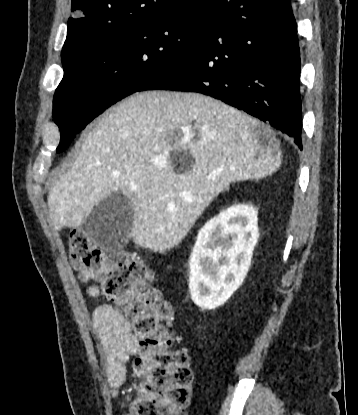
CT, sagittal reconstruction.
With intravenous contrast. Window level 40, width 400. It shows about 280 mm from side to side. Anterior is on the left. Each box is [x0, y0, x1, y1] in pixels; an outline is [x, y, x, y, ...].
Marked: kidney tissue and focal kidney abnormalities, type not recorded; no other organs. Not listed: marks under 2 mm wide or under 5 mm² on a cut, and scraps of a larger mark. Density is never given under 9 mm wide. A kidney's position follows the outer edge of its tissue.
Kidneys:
Right kidney tissue: outline [236, 204, 250, 204, 258, 209, 259, 236, 256, 241, 253, 255, 251, 257, 250, 268, 242, 285, 233, 293, 230, 299, 224, 304, 214, 309, 201, 309, 192, 301, 189, 290, 189, 261, 191, 251, 194, 247, 199, 231, 204, 224, 208, 220, 215, 217, 222, 210].
No focal lesion is recorded in the right kidney on this cut.